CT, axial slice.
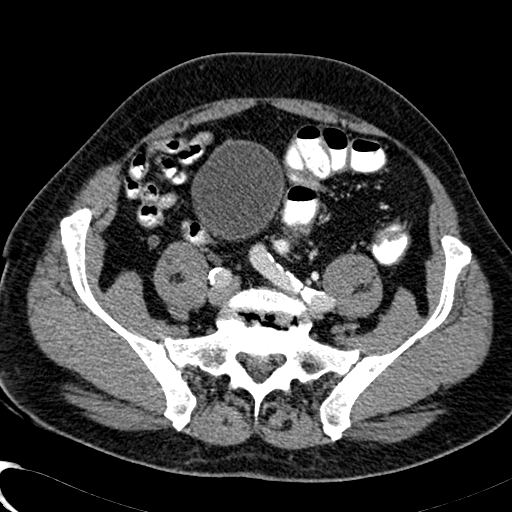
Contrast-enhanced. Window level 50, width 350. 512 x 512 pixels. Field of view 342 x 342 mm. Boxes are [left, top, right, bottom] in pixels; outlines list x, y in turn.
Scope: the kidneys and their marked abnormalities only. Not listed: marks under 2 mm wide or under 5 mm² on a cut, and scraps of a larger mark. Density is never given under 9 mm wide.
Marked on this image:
No kidney is on this slice, which lies about 5 cm below the level of the kidneys.